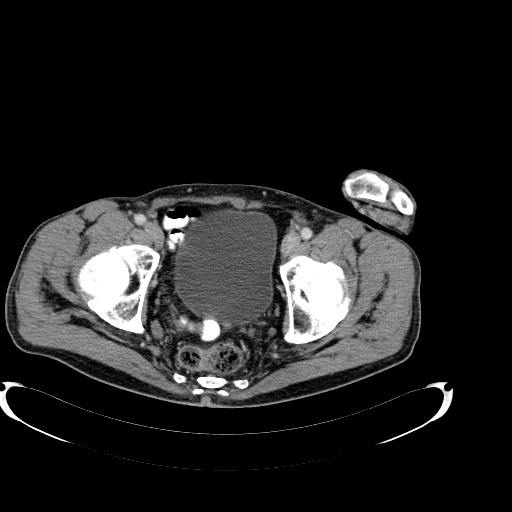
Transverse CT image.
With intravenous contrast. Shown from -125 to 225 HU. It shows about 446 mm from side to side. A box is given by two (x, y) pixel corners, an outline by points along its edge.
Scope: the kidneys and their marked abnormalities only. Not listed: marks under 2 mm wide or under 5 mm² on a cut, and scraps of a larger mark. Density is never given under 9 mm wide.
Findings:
The slice lies below the level of the kidneys, by roughly 15 cm; no kidney tissue is cut.